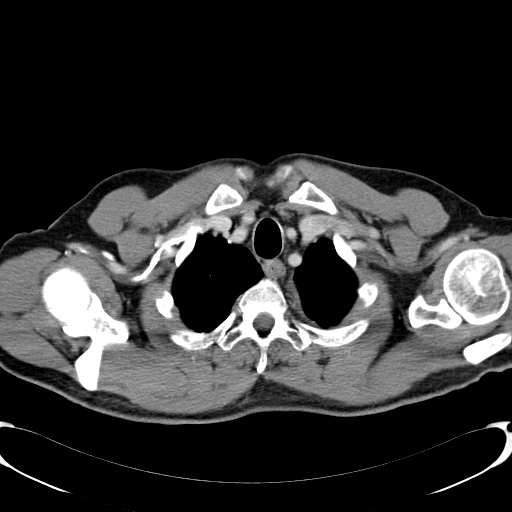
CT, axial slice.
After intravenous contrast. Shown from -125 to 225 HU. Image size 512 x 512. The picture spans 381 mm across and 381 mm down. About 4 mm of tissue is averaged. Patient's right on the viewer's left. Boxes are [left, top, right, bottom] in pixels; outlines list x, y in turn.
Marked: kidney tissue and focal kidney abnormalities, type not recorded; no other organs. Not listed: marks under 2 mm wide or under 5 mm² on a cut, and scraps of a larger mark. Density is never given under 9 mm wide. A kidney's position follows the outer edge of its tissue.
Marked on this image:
This slice is roughly 26 cm above the level of the kidneys and shows no kidney.